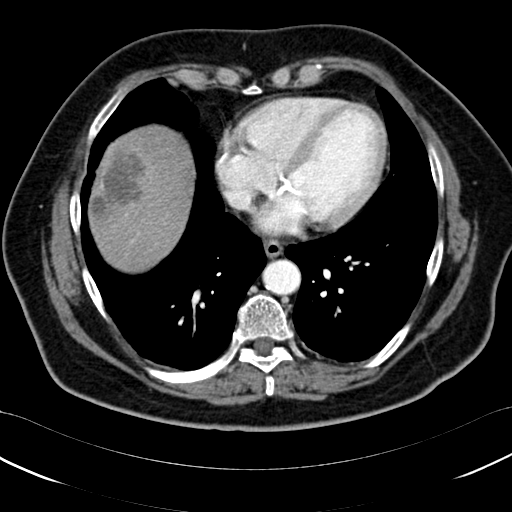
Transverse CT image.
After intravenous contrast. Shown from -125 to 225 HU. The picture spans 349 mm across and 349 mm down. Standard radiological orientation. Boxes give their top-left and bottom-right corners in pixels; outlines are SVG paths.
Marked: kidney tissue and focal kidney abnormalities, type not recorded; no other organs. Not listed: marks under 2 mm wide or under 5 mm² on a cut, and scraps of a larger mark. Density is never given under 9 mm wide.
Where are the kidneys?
No kidney is on this slice, which lies roughly 6 cm above the level of the kidneys.
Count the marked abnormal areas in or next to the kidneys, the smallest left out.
None.